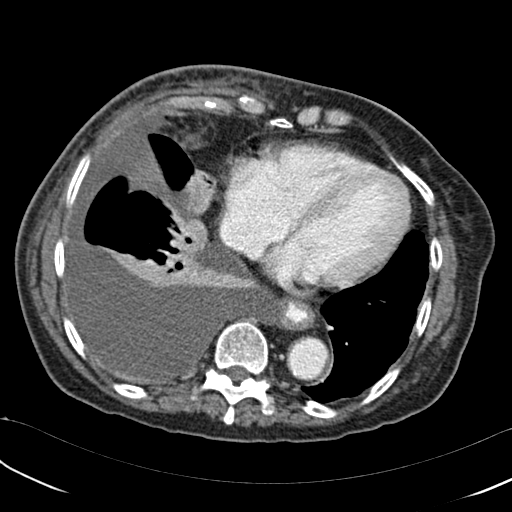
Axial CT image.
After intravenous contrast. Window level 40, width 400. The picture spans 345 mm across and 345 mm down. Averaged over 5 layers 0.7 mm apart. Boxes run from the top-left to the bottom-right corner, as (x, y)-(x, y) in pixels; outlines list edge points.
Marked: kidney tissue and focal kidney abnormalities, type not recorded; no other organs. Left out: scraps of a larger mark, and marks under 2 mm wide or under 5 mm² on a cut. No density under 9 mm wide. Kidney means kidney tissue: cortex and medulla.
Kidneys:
The slice lies above the level of the kidney, by roughly 6 cm; no kidney tissue is cut.